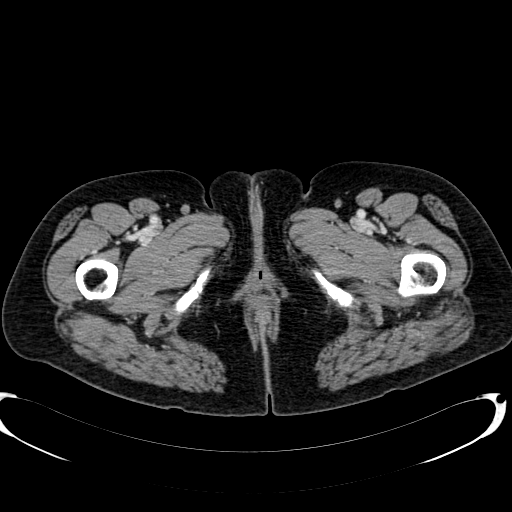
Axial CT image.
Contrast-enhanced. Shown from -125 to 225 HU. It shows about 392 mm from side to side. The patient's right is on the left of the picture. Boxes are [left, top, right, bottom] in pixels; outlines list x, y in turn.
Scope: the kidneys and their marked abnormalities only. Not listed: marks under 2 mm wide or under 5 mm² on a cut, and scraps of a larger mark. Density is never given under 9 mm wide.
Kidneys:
This slice is roughly 23 cm below the level of the kidneys and shows no kidney.